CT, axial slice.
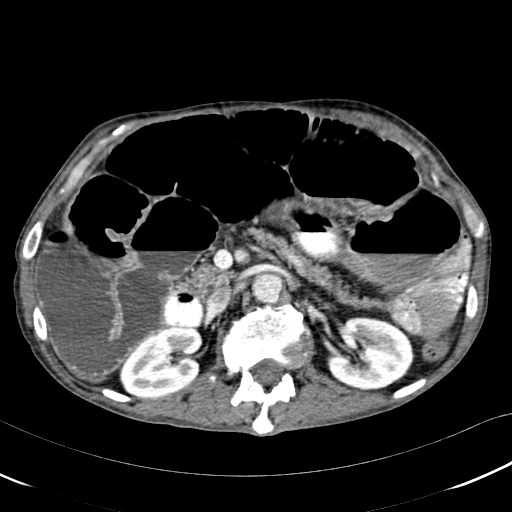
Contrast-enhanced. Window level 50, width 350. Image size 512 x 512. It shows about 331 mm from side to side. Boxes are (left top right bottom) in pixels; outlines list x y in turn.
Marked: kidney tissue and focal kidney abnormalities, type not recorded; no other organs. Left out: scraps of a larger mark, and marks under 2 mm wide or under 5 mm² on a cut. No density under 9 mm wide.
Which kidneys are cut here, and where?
Right kidney tissue: (119 327 204 399). The left renal parenchyma is at (327 317 414 391); the slice crosses its middle third.
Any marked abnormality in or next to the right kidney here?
No. No focal abnormality is marked in the right kidney on this image.
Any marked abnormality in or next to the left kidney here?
No. No focal lesion is recorded in the left kidney on this cut.